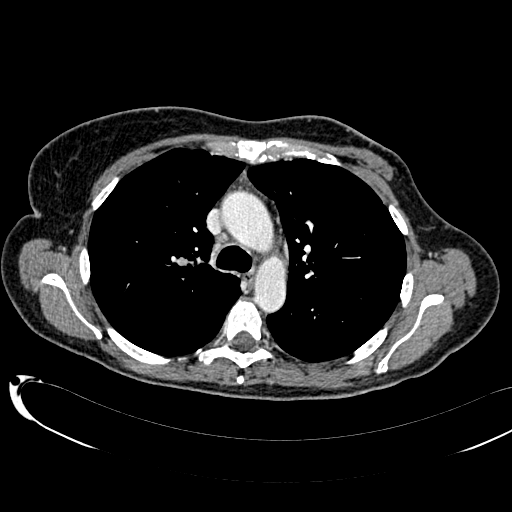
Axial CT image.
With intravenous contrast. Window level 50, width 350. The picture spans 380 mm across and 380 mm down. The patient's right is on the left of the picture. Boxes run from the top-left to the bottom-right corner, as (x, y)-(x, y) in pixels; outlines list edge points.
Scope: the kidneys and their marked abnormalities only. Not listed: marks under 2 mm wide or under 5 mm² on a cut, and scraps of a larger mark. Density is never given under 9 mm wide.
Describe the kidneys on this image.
The slice lies above the level of the kidneys, by roughly 17 cm; no kidney tissue is cut.